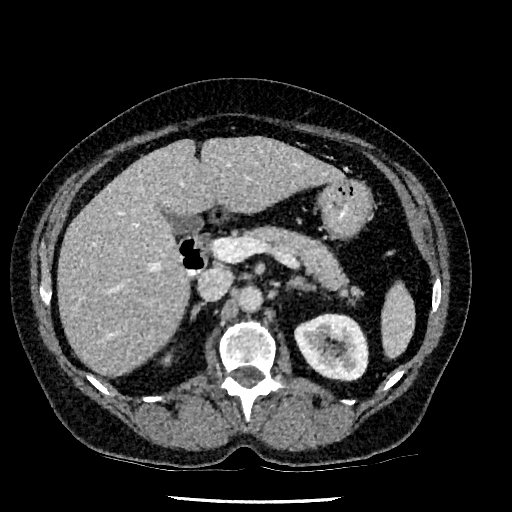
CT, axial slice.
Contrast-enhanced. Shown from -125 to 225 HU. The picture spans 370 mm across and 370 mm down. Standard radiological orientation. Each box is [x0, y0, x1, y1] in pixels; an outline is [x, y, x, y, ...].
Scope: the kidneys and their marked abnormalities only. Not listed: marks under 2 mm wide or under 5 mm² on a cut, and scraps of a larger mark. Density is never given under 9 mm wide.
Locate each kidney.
Right kidney tissue: [161, 354, 175, 368]. The left renal parenchyma is at [293, 313, 370, 383].
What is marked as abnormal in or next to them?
No abnormality is recorded in either kidney on this cut.